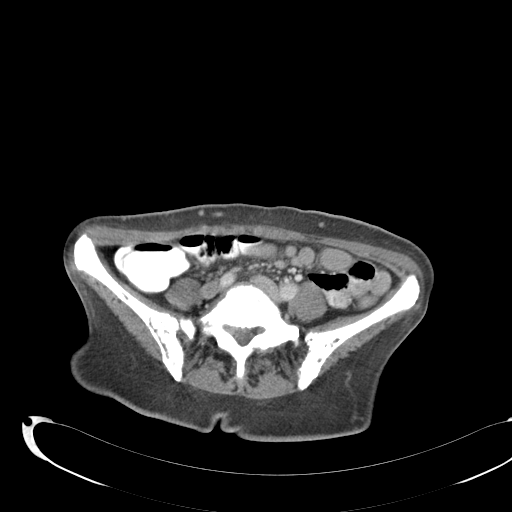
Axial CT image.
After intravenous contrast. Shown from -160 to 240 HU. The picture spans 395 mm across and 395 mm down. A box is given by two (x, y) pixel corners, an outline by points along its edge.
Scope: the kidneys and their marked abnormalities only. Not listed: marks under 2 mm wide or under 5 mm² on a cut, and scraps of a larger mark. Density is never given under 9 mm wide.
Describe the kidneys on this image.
The slice lies below the level of the kidneys, by less than 3 cm; no kidney tissue is cut.